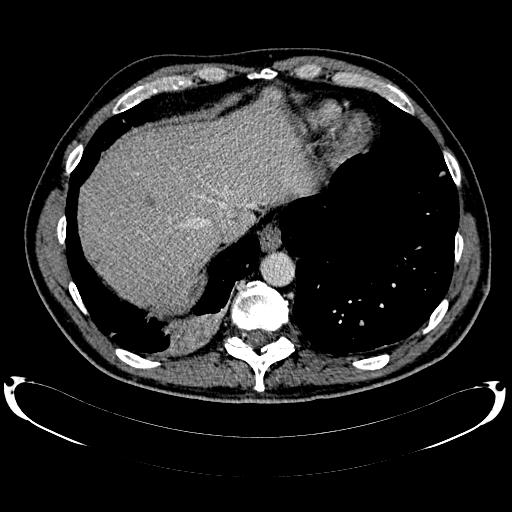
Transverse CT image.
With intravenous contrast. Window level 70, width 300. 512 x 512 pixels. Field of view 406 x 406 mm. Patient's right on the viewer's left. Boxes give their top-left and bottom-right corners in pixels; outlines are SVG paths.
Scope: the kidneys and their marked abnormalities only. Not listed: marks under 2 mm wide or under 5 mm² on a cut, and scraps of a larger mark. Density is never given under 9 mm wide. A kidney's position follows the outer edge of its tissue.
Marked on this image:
This slice is about 5 cm above the level of the kidneys and shows no kidney.